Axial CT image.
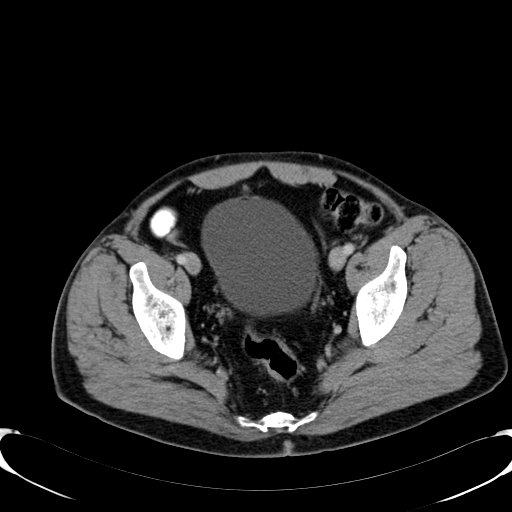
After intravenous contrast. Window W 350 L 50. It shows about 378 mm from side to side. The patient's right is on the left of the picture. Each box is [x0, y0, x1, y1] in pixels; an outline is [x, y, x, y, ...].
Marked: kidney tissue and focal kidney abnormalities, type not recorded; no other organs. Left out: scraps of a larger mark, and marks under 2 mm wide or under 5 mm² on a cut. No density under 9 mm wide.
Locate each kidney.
No kidney is on this slice, which lies roughly 11 cm below the level of the kidney.
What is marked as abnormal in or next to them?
None.